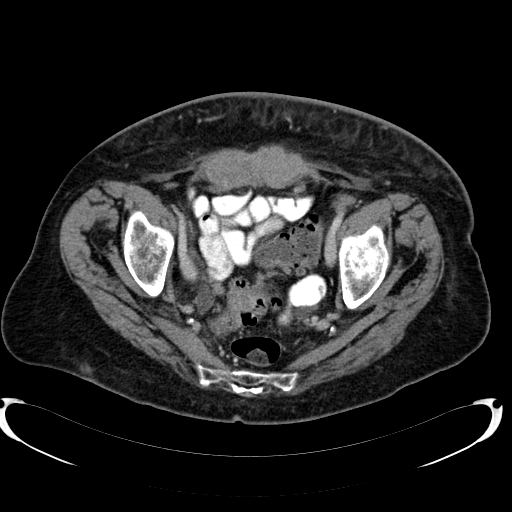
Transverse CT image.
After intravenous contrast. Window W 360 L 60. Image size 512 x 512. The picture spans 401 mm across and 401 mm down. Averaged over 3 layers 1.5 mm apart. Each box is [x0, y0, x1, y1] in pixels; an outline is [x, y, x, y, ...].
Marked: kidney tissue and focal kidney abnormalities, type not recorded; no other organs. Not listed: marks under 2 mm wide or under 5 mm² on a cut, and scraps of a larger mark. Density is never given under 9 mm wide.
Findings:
No kidney is on this slice, which lies roughly 11 cm below the level of the kidneys.